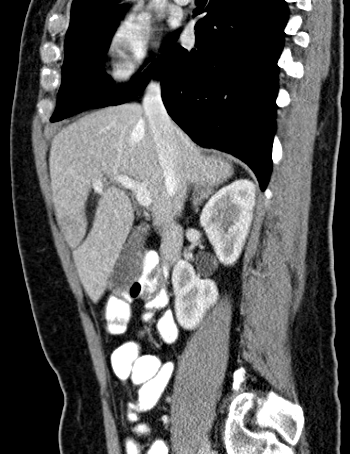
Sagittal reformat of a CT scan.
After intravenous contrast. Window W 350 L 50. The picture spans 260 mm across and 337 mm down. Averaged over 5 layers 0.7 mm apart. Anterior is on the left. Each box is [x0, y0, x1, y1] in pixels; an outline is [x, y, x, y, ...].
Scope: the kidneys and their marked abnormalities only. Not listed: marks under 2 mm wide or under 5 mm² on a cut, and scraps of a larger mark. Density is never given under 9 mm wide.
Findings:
Right kidney tissue: in two parts, outline [180, 260, 189, 261, 196, 274, 199, 277, 213, 283, 218, 292, 217, 299, 205, 311, 204, 317, 193, 328, 186, 328, 182, 326, 176, 313, 176, 298, 173, 289, 173, 274] and outline [240, 179, 250, 181, 255, 188, 251, 218, 240, 254, 232, 264, 224, 264, 220, 261, 216, 250, 210, 242, 208, 234, 200, 222, 200, 217, 204, 207, 220, 189].
The right kidney shows no marked abnormality here.